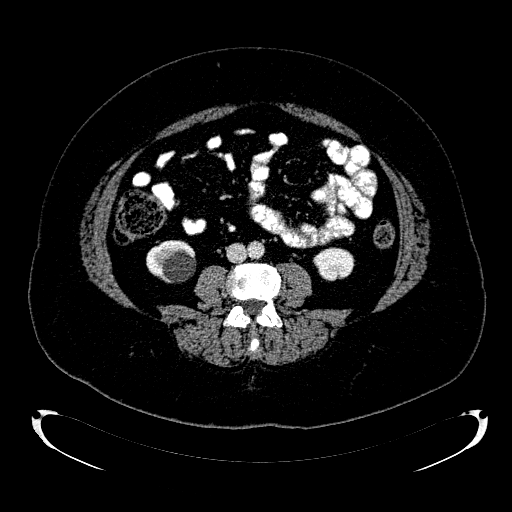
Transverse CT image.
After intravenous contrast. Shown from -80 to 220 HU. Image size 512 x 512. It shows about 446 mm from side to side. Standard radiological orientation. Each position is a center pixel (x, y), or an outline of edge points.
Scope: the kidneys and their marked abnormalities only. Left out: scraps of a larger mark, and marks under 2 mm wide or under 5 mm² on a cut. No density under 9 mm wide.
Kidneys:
Right kidney tissue: outline (170, 240) (184, 242) (193, 250) (194, 257) (181, 249) (180, 249) (176, 253) (170, 255) (164, 261) (162, 265) (163, 273) (170, 280) (169, 282) (162, 277) (153, 273) (150, 270) (147, 265) (147, 256) (149, 252) (155, 247) (161, 245) (165, 241); the slice crosses its lower third. Left kidney tissue: outline (331, 248) (340, 248) (346, 250) (354, 258) (354, 267) (352, 268) (352, 271) (349, 276) (335, 280) (327, 280) (321, 276) (315, 264) (315, 257) (321, 251), at the level of its lower third.
The right kidney has a focal lesion of 31 x 28 mm, posteromedial part, at center (179, 266); average density 15 HU, near water density, darker than the nearby kidney tissue (about 145 HU).
The left kidney shows no marked focal lesion here.